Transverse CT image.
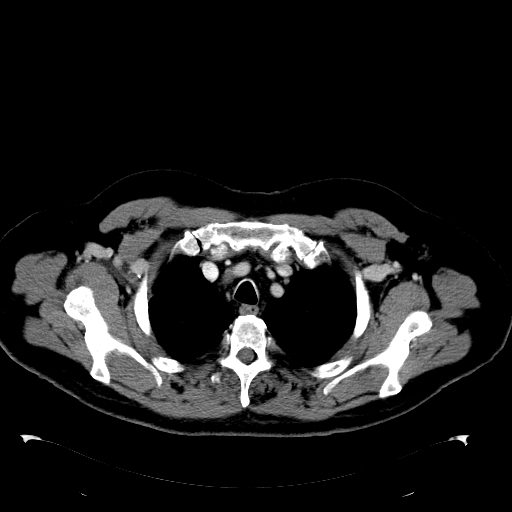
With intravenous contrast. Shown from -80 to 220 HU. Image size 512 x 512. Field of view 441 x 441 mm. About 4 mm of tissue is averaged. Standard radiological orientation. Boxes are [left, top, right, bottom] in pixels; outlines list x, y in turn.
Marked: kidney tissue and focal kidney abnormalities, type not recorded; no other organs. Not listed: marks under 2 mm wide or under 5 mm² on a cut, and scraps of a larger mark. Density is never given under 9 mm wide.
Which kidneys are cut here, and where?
No kidney is on this slice, which lies about 21 cm above the level of the kidneys.
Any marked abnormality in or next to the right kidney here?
No.
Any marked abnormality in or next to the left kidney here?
No.